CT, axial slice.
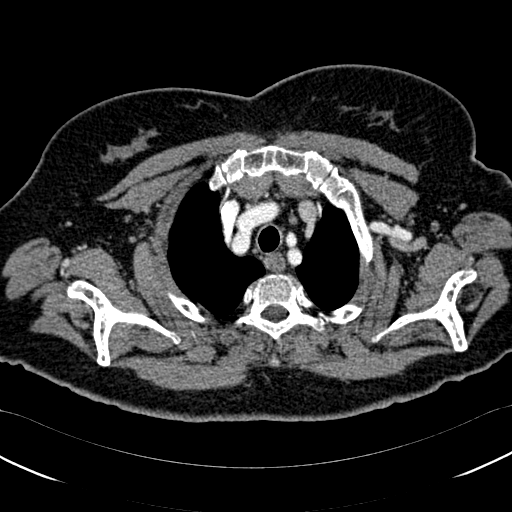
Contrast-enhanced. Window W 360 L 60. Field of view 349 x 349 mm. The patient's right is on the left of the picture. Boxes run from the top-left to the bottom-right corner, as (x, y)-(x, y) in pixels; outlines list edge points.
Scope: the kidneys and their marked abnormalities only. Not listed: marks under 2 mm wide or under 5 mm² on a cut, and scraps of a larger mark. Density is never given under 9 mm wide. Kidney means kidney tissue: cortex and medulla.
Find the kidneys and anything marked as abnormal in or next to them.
The slice lies above the level of the kidneys, by roughly 19 cm; no kidney tissue is cut.